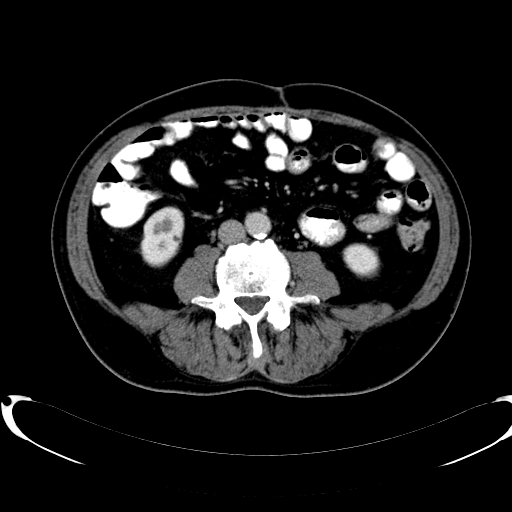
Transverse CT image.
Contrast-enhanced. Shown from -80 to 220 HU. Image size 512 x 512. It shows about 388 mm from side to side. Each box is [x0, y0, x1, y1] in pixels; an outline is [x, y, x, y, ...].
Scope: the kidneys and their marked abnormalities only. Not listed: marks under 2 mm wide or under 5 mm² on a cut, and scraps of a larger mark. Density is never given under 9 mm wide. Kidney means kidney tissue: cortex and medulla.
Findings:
Right kidney [141, 205, 187, 267]; the slice crosses its lower pole. The left renal parenchyma is at [342, 242, 381, 278], cut through its lower pole.
Right renal lesion, at [172, 235, 180, 242]; under 5 mm on this cut.